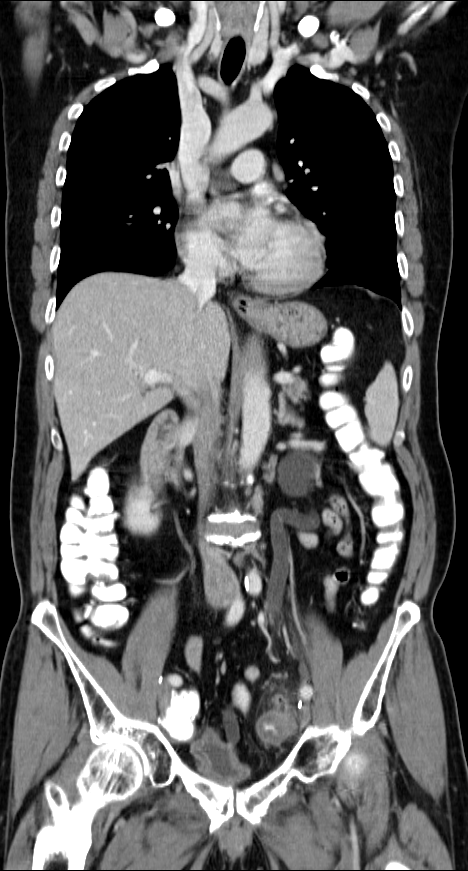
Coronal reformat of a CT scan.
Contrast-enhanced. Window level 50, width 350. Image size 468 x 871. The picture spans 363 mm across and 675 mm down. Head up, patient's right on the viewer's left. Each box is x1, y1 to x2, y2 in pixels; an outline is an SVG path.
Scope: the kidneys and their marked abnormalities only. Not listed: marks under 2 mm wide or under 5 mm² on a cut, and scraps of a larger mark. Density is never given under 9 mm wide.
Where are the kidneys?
Right kidney x1=124 y1=485 x2=160 y2=536. The left kidney is not seen on this cut.
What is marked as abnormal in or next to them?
The right kidney shows no marked lesion here.